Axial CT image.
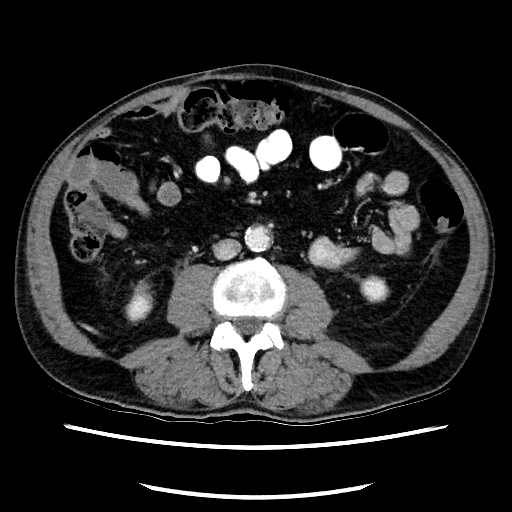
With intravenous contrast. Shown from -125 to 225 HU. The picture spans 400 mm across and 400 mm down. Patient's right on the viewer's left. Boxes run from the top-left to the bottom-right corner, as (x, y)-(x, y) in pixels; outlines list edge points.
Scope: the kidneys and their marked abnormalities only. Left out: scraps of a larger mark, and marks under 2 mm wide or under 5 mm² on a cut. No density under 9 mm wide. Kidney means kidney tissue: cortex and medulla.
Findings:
The right renal parenchyma is at (126, 289)-(154, 323), cut through its lower pole. Left kidney (360, 274)-(390, 303), at the level of its lower pole.
No focal lesion is recorded in either kidney on this cut.